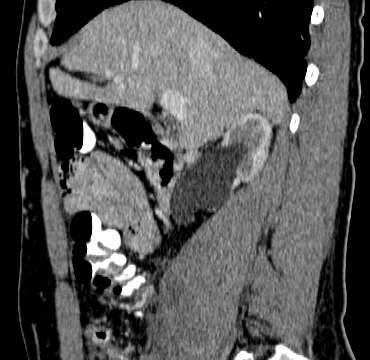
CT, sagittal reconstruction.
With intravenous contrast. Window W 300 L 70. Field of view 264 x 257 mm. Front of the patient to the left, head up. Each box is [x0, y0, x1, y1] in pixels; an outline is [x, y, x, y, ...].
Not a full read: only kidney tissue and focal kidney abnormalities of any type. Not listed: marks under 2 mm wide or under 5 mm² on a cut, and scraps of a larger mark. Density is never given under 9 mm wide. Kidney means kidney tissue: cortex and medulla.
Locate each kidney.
Right kidney tissue: [222, 112, 273, 185].
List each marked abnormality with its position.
The right kidney shows no marked abnormality here.